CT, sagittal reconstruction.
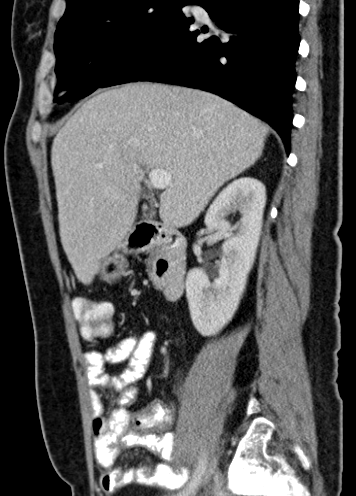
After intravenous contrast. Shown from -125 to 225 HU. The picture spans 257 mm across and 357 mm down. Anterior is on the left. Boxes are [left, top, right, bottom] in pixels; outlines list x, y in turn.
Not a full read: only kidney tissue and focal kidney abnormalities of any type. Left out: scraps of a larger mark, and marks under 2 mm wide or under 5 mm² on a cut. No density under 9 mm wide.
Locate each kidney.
Right kidney [183, 176, 268, 338].
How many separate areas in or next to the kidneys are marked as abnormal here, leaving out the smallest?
None to list on this cut.